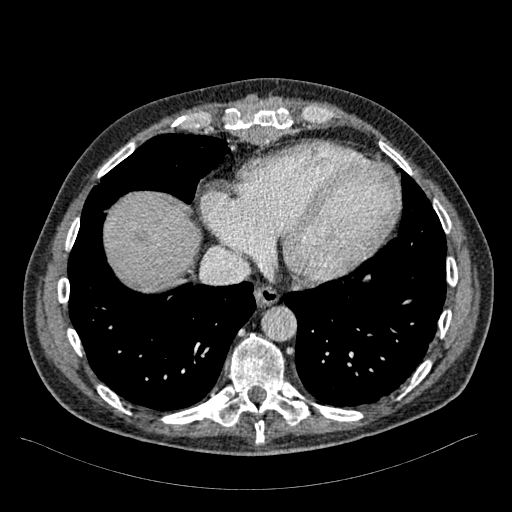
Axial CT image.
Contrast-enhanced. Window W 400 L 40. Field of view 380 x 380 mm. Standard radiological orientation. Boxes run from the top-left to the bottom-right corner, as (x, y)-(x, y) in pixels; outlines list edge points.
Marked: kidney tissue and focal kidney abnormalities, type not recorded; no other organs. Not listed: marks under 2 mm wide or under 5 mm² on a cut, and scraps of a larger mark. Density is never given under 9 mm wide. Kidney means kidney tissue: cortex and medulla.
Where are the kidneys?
The slice lies above the level of the kidneys, by about 7 cm; no kidney tissue is cut.
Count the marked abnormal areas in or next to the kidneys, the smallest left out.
None.